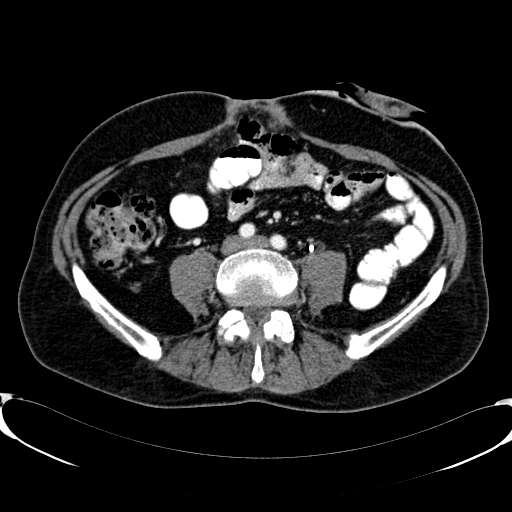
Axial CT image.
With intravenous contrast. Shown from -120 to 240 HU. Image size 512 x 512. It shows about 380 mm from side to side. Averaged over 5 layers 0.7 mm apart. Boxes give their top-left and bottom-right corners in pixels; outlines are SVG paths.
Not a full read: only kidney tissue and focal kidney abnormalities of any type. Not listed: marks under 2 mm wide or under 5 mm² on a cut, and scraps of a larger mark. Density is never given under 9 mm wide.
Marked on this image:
No kidney is on this slice, which lies roughly 5 cm below the level of the kidneys.